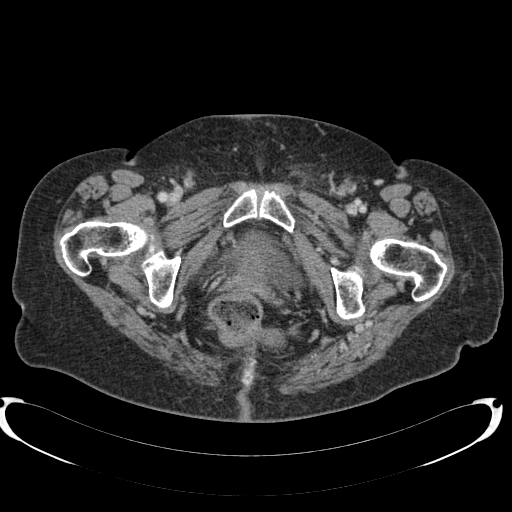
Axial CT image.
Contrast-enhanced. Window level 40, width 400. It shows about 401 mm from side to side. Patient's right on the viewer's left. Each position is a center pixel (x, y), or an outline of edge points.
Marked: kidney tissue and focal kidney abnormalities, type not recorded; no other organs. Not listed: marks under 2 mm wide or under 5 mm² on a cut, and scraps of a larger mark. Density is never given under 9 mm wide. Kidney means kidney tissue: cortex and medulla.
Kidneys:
This slice is about 16 cm below the level of the kidneys and shows no kidney.